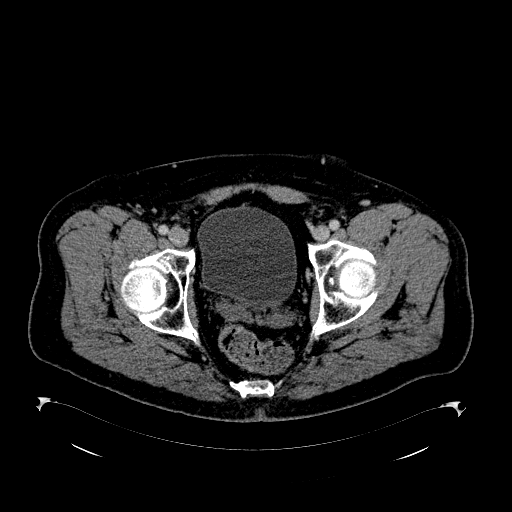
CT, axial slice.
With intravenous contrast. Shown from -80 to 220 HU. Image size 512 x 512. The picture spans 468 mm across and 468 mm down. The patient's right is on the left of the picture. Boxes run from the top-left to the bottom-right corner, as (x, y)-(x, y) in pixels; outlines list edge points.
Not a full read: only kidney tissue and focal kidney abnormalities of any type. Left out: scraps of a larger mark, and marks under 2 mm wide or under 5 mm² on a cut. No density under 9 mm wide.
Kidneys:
No kidney is on this slice, which lies roughly 20 cm below the level of the kidneys.